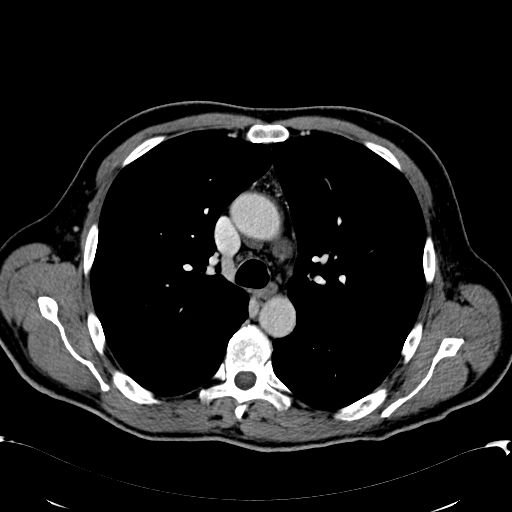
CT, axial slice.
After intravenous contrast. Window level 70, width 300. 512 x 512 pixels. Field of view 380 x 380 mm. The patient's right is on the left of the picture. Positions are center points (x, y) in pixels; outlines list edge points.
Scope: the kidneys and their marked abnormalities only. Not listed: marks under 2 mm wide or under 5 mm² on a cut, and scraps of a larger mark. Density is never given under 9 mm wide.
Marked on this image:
This slice is roughly 16 cm above the level of the kidneys and shows no kidney.